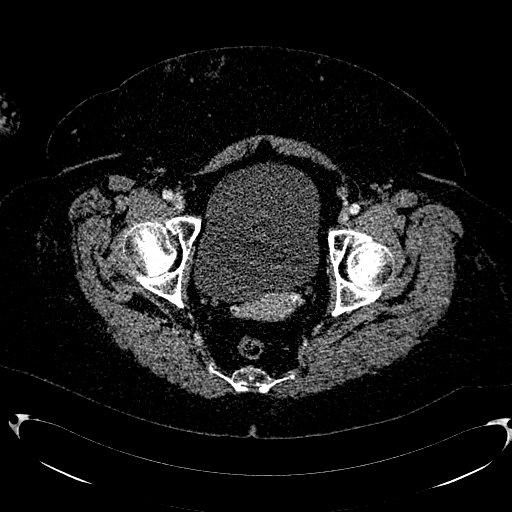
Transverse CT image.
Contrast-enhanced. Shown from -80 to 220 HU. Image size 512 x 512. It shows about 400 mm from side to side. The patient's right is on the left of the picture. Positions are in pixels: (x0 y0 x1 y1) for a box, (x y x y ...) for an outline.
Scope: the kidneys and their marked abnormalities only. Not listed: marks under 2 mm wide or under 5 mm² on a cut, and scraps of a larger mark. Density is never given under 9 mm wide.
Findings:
No kidney is on this slice, which lies roughly 12 cm below the level of the kidneys.